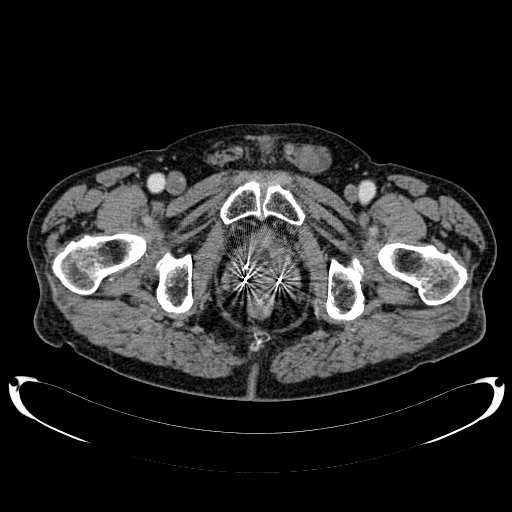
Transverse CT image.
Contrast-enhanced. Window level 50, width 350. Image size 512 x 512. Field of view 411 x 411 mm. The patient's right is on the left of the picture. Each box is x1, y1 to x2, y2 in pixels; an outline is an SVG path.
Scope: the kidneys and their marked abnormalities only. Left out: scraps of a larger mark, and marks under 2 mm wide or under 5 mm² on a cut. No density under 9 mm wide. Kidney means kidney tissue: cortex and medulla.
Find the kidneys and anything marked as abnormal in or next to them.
The slice lies below the level of the kidneys, by about 18 cm; no kidney tissue is cut.